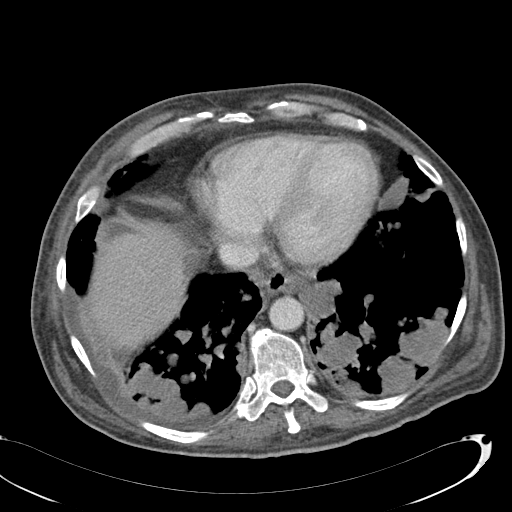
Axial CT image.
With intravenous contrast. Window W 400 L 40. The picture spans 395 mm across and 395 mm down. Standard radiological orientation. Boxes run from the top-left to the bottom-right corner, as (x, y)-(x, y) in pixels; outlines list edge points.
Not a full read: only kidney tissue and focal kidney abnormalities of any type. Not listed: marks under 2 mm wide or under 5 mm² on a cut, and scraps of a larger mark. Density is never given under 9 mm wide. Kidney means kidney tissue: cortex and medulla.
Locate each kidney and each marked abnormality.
The slice lies above the level of the kidneys, by roughly 5 cm; no kidney tissue is cut.